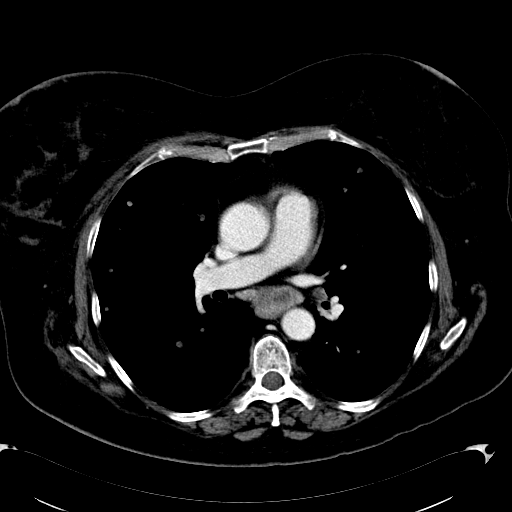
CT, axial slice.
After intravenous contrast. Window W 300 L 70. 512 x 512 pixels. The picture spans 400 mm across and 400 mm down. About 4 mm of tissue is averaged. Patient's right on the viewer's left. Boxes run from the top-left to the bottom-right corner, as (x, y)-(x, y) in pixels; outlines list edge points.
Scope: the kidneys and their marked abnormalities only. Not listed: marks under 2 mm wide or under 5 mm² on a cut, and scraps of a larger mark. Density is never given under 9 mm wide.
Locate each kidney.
The slice lies above the level of the kidneys, by roughly 11 cm; no kidney tissue is cut.
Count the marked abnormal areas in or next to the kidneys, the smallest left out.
None.